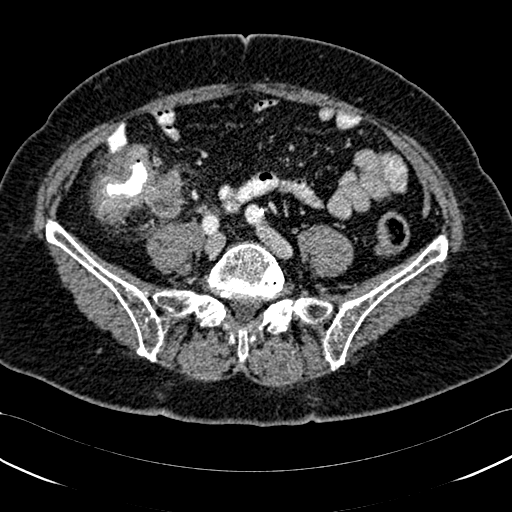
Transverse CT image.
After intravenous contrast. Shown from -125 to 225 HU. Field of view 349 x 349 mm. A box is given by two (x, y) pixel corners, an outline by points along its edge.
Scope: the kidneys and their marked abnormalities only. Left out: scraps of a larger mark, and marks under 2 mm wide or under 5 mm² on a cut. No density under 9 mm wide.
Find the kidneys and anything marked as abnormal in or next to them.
The slice lies below the level of the kidneys, by about 4 cm; no kidney tissue is cut.